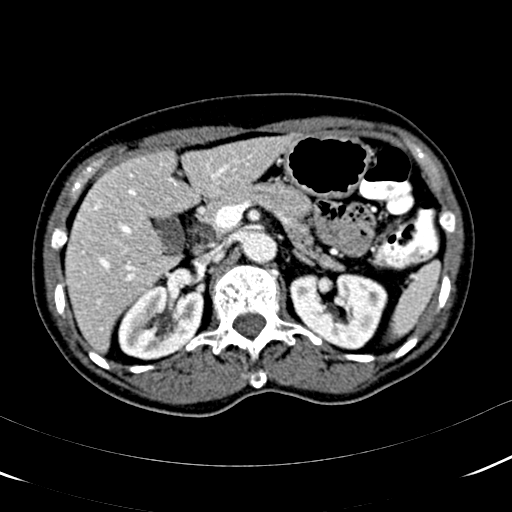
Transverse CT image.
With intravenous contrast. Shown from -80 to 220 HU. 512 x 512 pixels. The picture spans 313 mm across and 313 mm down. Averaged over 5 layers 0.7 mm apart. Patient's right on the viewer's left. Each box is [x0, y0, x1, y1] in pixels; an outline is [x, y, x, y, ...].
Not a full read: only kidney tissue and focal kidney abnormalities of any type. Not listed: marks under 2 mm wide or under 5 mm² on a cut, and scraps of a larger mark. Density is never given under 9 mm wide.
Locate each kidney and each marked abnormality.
Right kidney tissue: outline [154, 288, 160, 288, 166, 291, 165, 312, 156, 318, 151, 324, 151, 326, 158, 335, 162, 336, 174, 330, 176, 321, 172, 314, 174, 311, 174, 306, 176, 305, 176, 300, 190, 292, 196, 292, 203, 296, 203, 314, 199, 327, 194, 335, 178, 351, 154, 360, 142, 360, 140, 358, 127, 354, 120, 346, 119, 330, 124, 318, 131, 307, 145, 293]. Left kidney tissue: outline [345, 274, 353, 274, 356, 276, 362, 276, 371, 279, 380, 284, 386, 292, 386, 303, 377, 329, 372, 337, 361, 349, 344, 349, 337, 345, 331, 344, 312, 330, 299, 317, 294, 309, 292, 302, 291, 284, 293, 281, 300, 277, 313, 277, 318, 281, 318, 291, 326, 313, 336, 322, 344, 324, 350, 318, 351, 314, 346, 310, 346, 302, 344, 297, 342, 299, 341, 295, 340, 297, 337, 284, 339, 277].
No abnormality is recorded in either kidney on this cut.